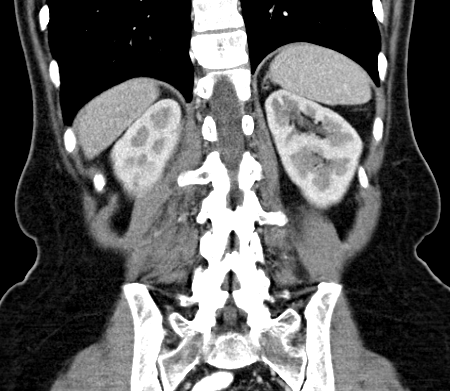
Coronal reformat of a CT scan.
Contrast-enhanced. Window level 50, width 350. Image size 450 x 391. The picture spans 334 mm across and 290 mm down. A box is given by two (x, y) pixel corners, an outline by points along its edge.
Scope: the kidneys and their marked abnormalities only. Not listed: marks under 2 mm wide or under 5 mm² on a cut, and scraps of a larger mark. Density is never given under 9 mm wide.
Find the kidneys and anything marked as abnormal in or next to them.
Right kidney (109, 97)-(183, 196). Left kidney tissue: (264, 88)-(364, 207).
No focal lesion is recorded in either kidney on this cut.